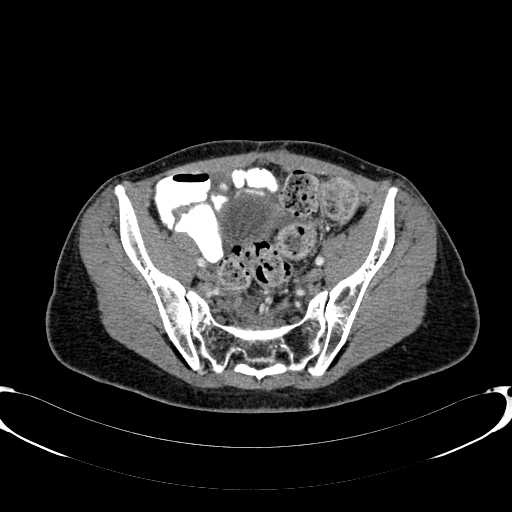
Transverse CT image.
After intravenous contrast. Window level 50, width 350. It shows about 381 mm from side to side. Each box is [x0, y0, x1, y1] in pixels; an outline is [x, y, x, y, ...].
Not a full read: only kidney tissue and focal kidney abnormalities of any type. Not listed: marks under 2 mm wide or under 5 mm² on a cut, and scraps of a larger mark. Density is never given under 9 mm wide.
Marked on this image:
This slice is roughly 8 cm below the level of the kidneys and shows no kidney.